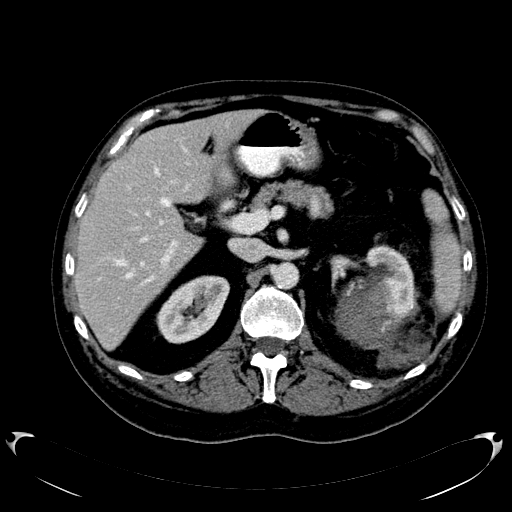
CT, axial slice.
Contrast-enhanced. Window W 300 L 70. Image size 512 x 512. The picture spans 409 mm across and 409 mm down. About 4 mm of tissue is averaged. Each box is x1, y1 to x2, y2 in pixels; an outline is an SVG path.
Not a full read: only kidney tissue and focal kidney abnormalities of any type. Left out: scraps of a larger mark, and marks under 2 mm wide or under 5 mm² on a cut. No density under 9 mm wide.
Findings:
Right kidney x1=156 y1=275 x2=231 y2=346. Left kidney tissue: outline M379 245L392 248L397 252L401 253L407 259L409 266L412 269L414 290L417 298L418 310L416 314L405 325H402L400 321L393 319L389 315V310L386 301V291L384 287V278L375 273H368L369 267L366 263L367 253L369 250L374 247H378Z.
The left kidney has a focal abnormality of 85 x 57 mm, outline M368 273H376L384 277V286L386 290V300L389 309V314L394 319L402 322V327L400 329L404 333L419 329L428 331L433 335L432 345L426 357L416 361H415L417 363L411 366L410 368H379L377 365V357L379 352L378 349H366L365 347H361V345L348 341L338 328L337 306L341 293L354 279L356 282L360 280L363 276H365Z; average density 35 HU, darker than the nearby kidney tissue (about 90 HU).
The right kidney shows no marked focal abnormality here.